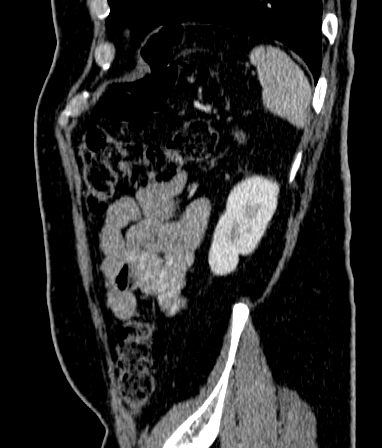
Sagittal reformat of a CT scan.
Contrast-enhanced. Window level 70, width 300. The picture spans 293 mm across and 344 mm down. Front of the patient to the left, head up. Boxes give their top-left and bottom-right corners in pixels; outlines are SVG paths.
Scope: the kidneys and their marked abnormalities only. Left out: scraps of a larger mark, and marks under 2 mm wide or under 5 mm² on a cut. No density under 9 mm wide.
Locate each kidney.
Left kidney tissue: outline M247 176H265L267 178L277 180L281 184V191L278 196L276 211L270 220V223L266 228L265 234L256 250L252 254H246L244 256H241L239 258L238 265L233 272L222 277H217L212 272L209 266V250L212 245L214 231L216 229L218 221L221 218V215L226 208L227 198L231 190L240 180Z.
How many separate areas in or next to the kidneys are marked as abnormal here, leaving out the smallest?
None.
The left kidney shows no marked lesion here.